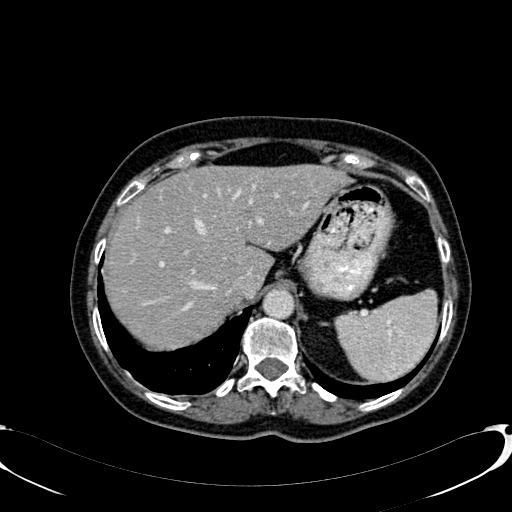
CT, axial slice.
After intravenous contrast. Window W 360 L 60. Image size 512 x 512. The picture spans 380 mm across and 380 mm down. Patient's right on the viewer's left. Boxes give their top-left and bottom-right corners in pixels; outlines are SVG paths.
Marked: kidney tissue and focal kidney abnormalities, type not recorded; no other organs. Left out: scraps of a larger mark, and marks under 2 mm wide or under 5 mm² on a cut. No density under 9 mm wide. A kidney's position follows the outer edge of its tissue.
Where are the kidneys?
No kidney is on this slice, which lies less than 3 cm above the level of the kidneys.
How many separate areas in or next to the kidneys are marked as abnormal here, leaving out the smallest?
None.